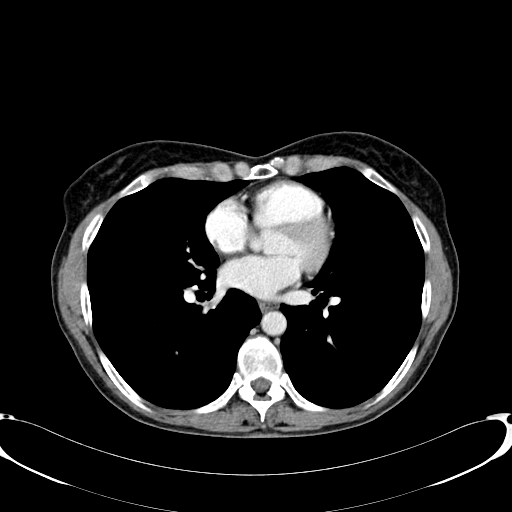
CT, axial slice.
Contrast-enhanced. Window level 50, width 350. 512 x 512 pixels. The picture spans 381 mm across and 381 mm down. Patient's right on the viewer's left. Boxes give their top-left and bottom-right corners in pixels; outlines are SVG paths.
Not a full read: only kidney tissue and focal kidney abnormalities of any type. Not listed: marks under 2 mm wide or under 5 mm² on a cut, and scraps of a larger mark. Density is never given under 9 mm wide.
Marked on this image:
No kidney is on this slice, which lies roughly 11 cm above the level of the kidneys.